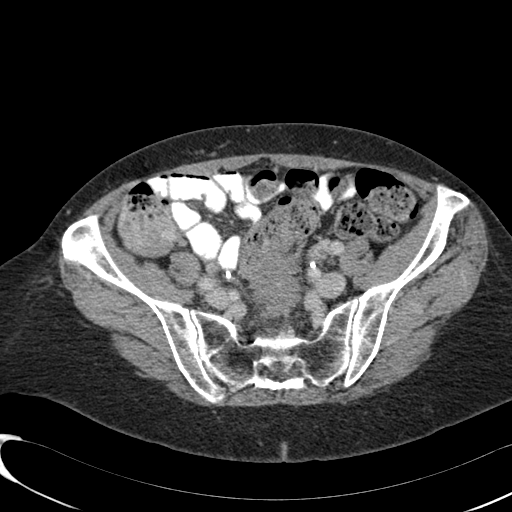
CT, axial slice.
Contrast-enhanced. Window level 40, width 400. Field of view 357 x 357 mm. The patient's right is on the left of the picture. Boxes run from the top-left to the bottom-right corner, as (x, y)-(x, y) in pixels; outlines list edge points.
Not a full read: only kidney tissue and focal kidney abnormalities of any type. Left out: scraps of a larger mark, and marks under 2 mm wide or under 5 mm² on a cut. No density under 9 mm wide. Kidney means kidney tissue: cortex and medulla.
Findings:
This slice is about 9 cm below the level of the kidneys and shows no kidney.